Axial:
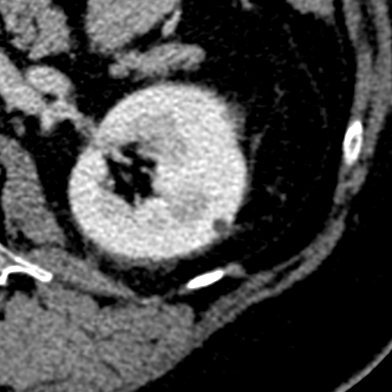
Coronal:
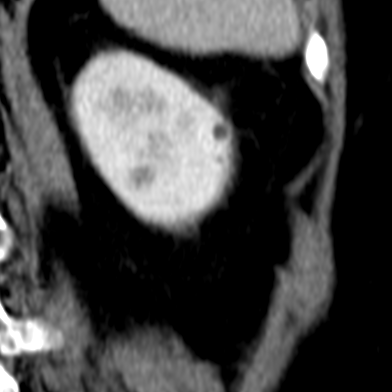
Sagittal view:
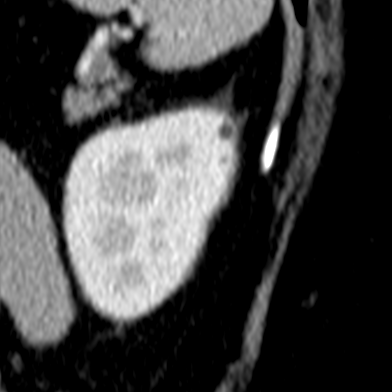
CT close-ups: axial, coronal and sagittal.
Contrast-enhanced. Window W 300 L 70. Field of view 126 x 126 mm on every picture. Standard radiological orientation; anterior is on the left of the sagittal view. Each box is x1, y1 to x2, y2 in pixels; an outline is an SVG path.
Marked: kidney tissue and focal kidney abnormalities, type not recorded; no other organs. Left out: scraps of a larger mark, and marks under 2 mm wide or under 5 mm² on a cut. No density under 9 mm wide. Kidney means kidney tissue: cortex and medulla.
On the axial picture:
The left renal parenchyma is at x1=67 y1=82 x2=249 y2=271.
- The left kidney has a focal abnormality of 6 x 5 mm, posterolateral part, at x1=213 y1=216 x2=231 y2=236.
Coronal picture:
Left kidney tissue: x1=70 y1=46 x2=234 y2=237.
- Focal abnormality of the left kidney, at x1=134 y1=168 x2=148 y2=184; only its edge is cut here.
- The left kidney has a focal abnormality of 5 x 5 mm, lateral part, at x1=213 y1=122 x2=230 y2=142.
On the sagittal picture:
Left kidney tissue: x1=60 y1=102 x2=241 y2=328.
- 6 x 5 mm focal abnormality of the left kidney, posterior part, at x1=217 y1=121 x2=236 y2=142.
The focal abnormality at x1=213 y1=216 x2=231 y2=236 (axial), x1=213 y1=122 x2=230 y2=142 (coronal) and x1=217 y1=121 x2=236 y2=142 (sagittal) is one and the same: left kidney, posterolateral part, at the junction of the middle third and upper third, 4 mm wide, 5 mm deep and 5 mm tall on these cuts.